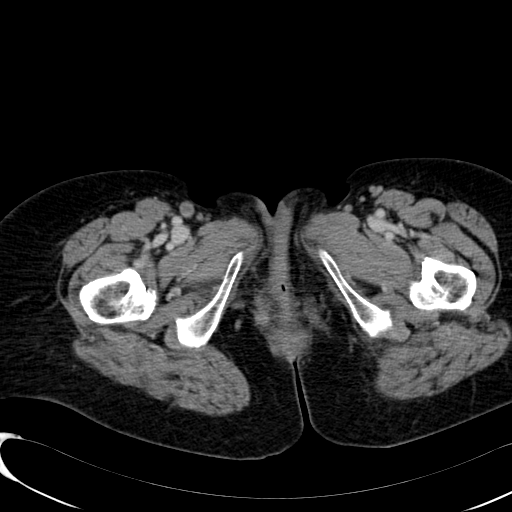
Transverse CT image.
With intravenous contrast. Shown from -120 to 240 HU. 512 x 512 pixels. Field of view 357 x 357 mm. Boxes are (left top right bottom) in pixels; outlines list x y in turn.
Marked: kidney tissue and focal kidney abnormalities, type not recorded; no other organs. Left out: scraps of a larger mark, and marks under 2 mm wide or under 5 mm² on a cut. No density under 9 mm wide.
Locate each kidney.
The slice lies below the level of the kidneys, by roughly 22 cm; no kidney tissue is cut.
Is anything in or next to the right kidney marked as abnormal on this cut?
No.
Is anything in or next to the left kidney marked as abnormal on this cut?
No.